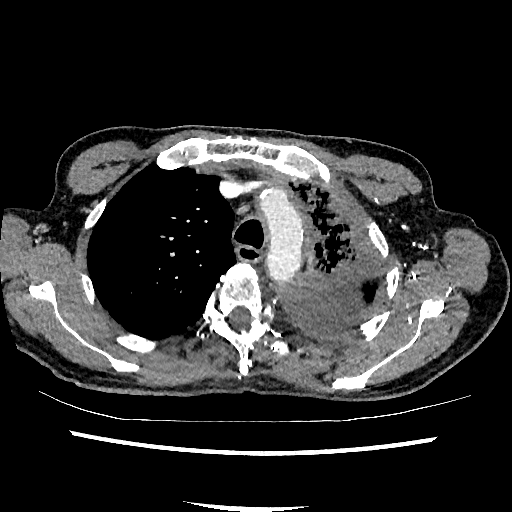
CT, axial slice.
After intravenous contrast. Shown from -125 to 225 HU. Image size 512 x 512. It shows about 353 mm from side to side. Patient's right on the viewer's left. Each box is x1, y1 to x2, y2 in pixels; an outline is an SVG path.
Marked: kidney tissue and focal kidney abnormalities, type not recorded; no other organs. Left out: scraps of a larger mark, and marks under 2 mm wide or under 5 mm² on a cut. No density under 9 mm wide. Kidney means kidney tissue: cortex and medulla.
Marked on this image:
No kidney is on this slice, which lies about 18 cm above the level of the kidneys.